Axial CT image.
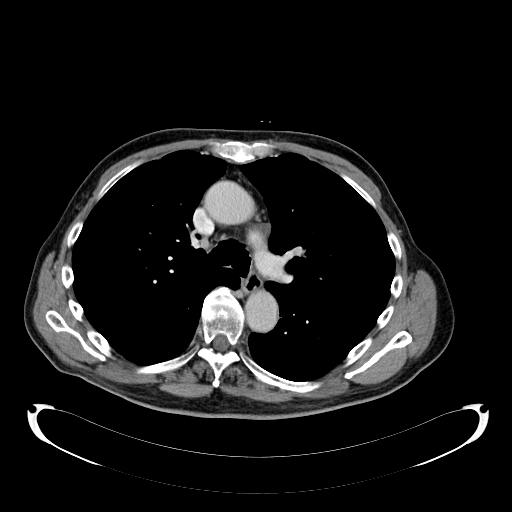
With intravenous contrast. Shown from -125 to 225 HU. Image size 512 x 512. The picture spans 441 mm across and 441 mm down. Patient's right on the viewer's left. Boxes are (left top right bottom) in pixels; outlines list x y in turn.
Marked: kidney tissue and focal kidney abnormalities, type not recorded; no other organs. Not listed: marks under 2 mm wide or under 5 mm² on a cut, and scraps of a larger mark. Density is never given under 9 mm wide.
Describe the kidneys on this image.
The slice lies above the level of the kidneys, by roughly 16 cm; no kidney tissue is cut.